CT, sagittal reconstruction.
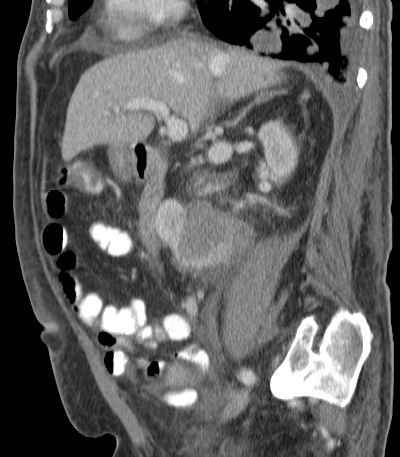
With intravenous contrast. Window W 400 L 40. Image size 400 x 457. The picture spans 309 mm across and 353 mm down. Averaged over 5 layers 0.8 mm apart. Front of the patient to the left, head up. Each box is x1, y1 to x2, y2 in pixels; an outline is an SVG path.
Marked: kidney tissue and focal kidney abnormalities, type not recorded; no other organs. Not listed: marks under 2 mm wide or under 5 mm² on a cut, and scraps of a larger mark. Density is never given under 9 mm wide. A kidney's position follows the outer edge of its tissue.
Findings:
Right kidney tissue: in two parts, outline M168 200L178 201L181 203V206L183 208L186 210H190L192 214L181 221H172L166 226L161 228L160 233H157L155 231V221L157 212L162 204Z and outline M277 120L280 121L290 133V135L296 143L298 152L296 166L293 172L284 181H277L268 169L265 157V150L259 139V131L262 126L269 121Z.
[{"finding": "focal lesion", "kidney": "right", "size": "74 mm", "density": "about 60 HU inside, darker than the nearby kidney tissue (about 90 HU)", "location": "outline M201 204H208L222 212L230 213L241 220H255L249 223L255 227L253 236L251 238L252 241L249 244L253 247V251L241 256L245 257V260L243 262L233 265L216 267L212 270H207L205 272L206 274H220L232 278L231 281L225 284L210 285L203 283L200 278H189L184 276L183 272L178 271L169 263L172 261L171 254L174 251V250L170 248L166 244L165 239L159 235L160 228L172 220L179 221L185 218L192 212L191 210H193L196 206H199Z"}]